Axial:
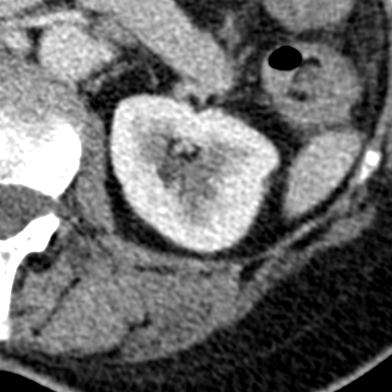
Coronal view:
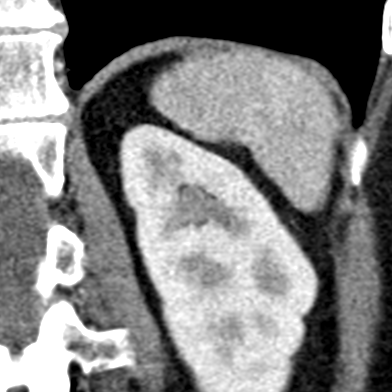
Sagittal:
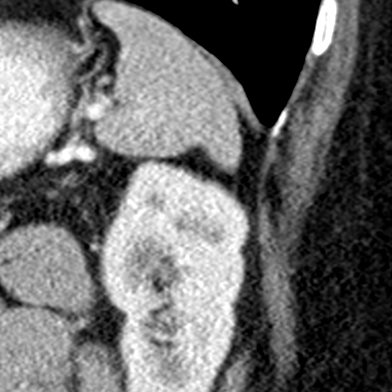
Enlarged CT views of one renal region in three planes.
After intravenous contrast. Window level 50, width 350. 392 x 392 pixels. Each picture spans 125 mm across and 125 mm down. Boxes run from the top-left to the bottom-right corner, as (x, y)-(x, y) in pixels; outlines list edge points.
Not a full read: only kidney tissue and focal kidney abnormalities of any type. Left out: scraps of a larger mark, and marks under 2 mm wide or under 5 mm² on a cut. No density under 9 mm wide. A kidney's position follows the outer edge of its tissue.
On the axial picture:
The left renal parenchyma is at (107, 91)-(284, 255), cut through its upper third.
The left kidney shows no marked abnormality here.
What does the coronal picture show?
The left renal parenchyma is at (117, 121)-(321, 391).
No focal abnormality is marked in the left kidney on this image.
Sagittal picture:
Left kidney tissue: (98, 157)-(252, 391).
No focal abnormality is marked in the left kidney on this image.